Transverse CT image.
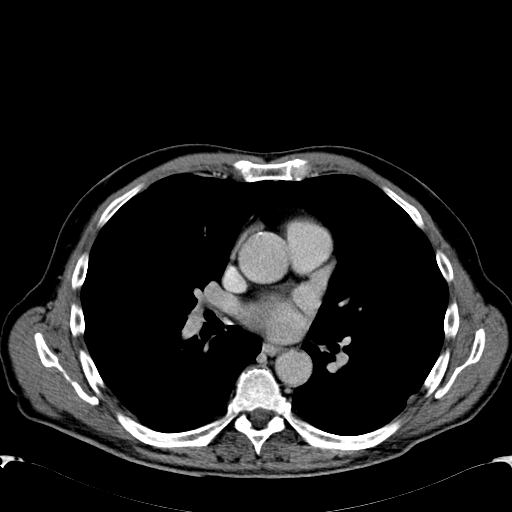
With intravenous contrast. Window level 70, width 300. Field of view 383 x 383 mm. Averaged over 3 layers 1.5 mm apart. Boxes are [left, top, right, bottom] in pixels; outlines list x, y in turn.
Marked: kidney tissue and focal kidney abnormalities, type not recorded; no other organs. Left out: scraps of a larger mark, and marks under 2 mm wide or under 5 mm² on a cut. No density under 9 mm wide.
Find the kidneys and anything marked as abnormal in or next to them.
No kidney is on this slice, which lies about 12 cm above the level of the kidneys.